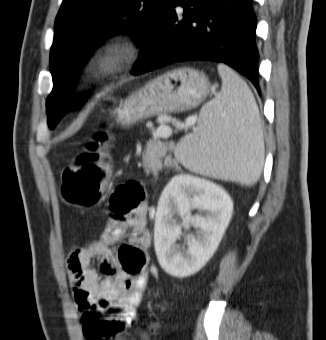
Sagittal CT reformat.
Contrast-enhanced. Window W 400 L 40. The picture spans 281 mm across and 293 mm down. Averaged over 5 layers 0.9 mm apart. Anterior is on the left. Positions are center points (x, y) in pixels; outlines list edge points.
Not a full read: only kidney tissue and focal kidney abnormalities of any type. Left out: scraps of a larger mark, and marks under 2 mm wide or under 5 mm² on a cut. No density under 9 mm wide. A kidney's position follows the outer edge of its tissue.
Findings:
Left kidney tissue: outline (181, 174) (188, 174) (203, 178) (228, 192) (233, 202) (233, 212) (221, 242) (206, 265) (191, 277) (187, 277) (185, 279) (177, 279) (167, 274) (158, 262) (154, 247) (154, 228) (159, 198) (170, 181).
The left kidney shows no marked abnormality here.